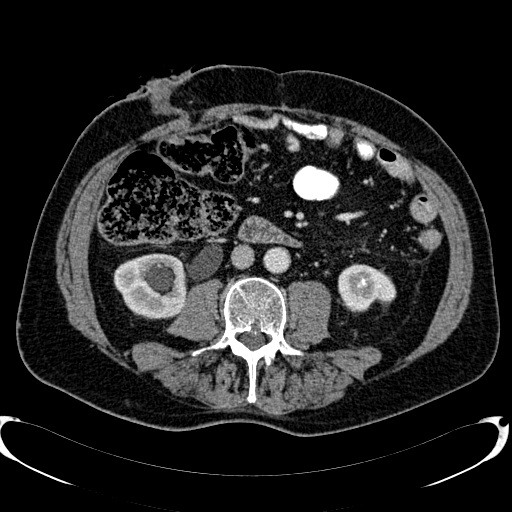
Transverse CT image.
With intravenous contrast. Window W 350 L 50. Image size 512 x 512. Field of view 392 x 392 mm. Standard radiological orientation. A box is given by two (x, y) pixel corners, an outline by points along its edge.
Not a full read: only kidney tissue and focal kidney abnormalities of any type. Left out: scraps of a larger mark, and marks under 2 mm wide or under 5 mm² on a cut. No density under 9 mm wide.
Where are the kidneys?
Right kidney tissue: (113, 252)-(187, 321). Left kidney (336, 262)-(398, 313); the slice crosses its lower pole.
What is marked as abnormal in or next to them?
No focal abnormality is marked in either kidney on this image.